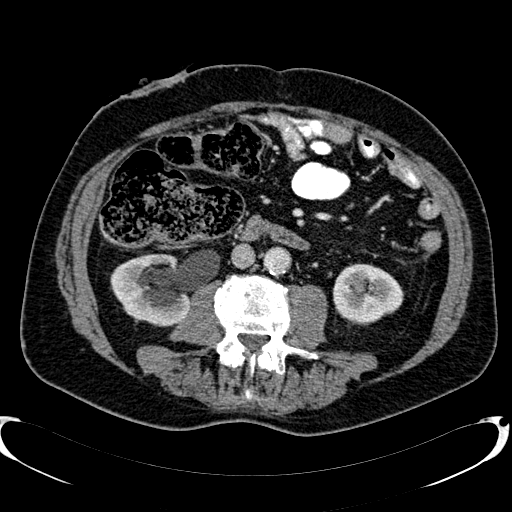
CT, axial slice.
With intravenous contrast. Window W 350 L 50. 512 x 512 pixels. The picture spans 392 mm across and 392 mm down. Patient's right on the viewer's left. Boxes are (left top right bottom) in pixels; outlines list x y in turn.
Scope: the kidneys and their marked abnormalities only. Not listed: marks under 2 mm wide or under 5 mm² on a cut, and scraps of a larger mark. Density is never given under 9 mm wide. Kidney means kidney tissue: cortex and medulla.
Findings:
Right kidney tissue: outline (151 254 165 254 174 257 176 263 175 265 164 263 149 266 148 268 142 271 140 282 138 283 138 284 143 289 145 289 146 293 156 304 167 302 168 300 171 300 175 296 180 294 187 295 189 299 188 315 179 323 176 323 174 325 168 325 167 327 150 323 147 320 136 320 134 317 129 315 125 311 124 305 120 302 114 290 112 289 111 278 116 268 118 268 120 265 126 263 129 260). Left kidney tissue: outline (355 264 372 265 376 268 384 270 386 273 392 276 400 285 402 292 404 293 401 306 397 310 386 313 380 319 372 321 371 323 357 323 356 321 351 321 342 316 337 311 336 304 334 303 334 285 336 284 337 277 340 275 342 270 347 266); the slice crosses its lower third.
No focal abnormality is marked in either kidney on this image.